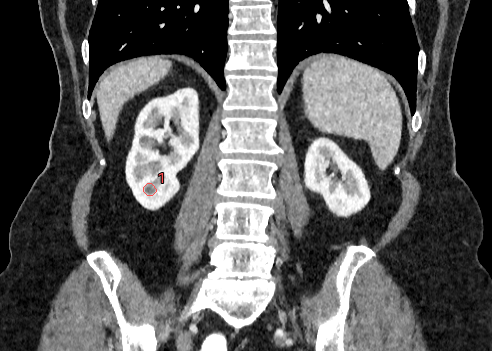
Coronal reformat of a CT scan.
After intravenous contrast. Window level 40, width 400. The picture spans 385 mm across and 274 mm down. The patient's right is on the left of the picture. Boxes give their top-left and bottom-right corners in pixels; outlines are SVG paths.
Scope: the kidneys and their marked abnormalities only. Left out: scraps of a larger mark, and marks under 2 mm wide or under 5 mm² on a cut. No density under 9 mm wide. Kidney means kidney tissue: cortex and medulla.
Right kidney tissue: outline M181 88H193L199 95V106L197 109L199 146L191 160L177 174L179 186L176 192L162 206L153 210L142 206L127 183V178L125 174L127 158L133 145V138L135 135V126L137 118L145 106L153 99L157 97L166 96Z. Left kidney tissue: outline M320 137H327L329 139H332L359 167L363 173L369 187L370 199L367 201L366 206L356 212L350 214L335 213L328 206L323 197L319 193L311 191L307 185L304 177L306 158L313 141Z.
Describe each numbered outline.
1. The right kidney has a lesion of 8 mm, lower third.
Marked but not outlined on the picture:
The right kidney has a lesion of 7 mm, lateral middle third, at x1=139 y1=135 x2=150 y2=144.